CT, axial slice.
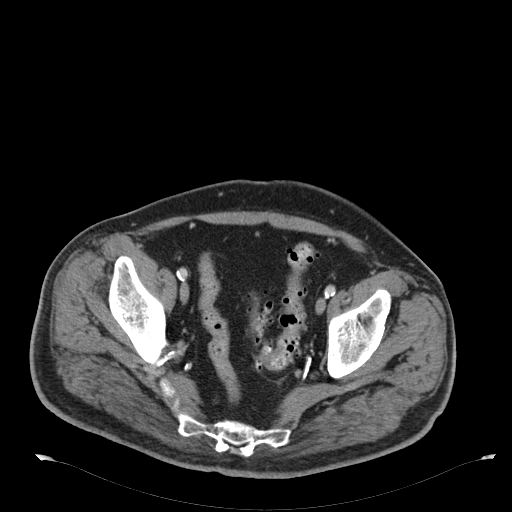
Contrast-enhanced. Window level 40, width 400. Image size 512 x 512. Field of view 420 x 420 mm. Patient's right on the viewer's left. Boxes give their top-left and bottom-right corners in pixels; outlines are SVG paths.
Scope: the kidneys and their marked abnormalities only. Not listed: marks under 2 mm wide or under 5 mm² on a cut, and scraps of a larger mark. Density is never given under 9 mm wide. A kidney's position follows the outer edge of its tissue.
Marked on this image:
This slice is roughly 15 cm below the level of the kidneys and shows no kidney.